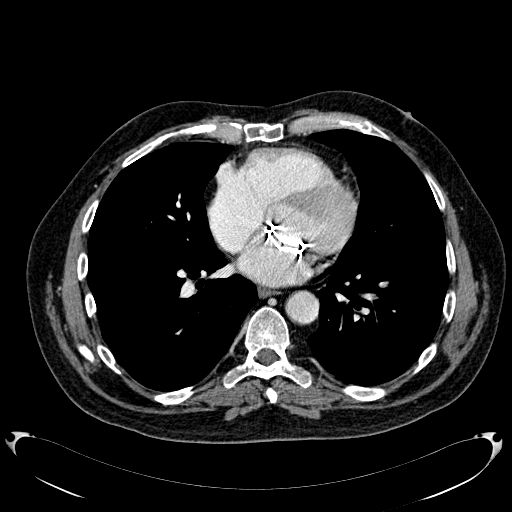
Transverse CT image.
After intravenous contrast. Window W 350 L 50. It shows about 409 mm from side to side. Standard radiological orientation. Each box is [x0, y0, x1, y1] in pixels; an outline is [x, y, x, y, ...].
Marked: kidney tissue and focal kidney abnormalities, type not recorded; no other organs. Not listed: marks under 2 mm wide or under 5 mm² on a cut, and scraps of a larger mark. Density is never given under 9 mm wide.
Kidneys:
No kidney is on this slice, which lies roughly 8 cm above the level of the kidneys.